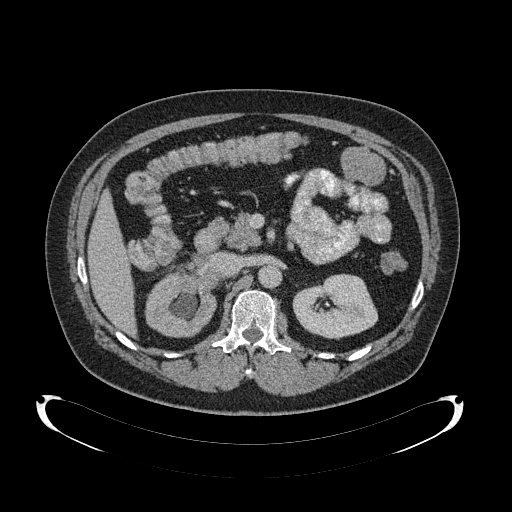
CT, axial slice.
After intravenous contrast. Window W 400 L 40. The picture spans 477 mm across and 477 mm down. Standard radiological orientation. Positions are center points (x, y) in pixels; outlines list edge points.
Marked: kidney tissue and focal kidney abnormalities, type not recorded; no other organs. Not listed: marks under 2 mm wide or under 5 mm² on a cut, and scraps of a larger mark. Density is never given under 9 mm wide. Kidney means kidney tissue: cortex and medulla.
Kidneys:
Right kidney tissue: outline (174, 273) (190, 273) (189, 280) (191, 284) (188, 288) (189, 291) (181, 291) (174, 299) (170, 307) (171, 312) (177, 318) (189, 321) (194, 316) (195, 312) (199, 309) (202, 303) (202, 299) (204, 297) (203, 296) (213, 296) (216, 302) (216, 309) (213, 316) (202, 330) (196, 334) (186, 337) (167, 336) (161, 332) (154, 330) (147, 322) (148, 296) (157, 284) (165, 277). Left kidney tissue: outline (341, 275) (356, 276) (363, 282) (370, 300) (377, 313) (376, 321) (373, 325) (371, 324) (365, 330) (344, 337) (326, 337) (310, 332) (300, 322) (295, 313) (294, 301) (296, 296) (301, 291) (310, 289) (312, 287) (321, 288) (324, 281) (327, 278).
| Finding and side | Description | Size on this cut | Attenuation | Position |
|---|---|---|---|---|
| focal lesion, right kidney | anteromedial part | 32 mm | attenuation near 70 HU, close to the kidney tissue beside it (about 60 HU) | center (204, 277) |
No focal abnormality is marked in the left kidney on this image.